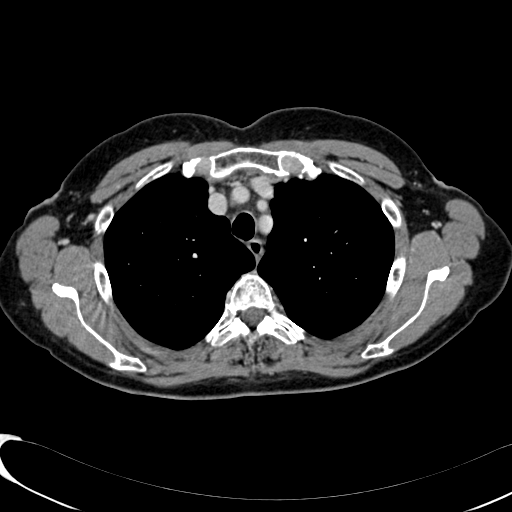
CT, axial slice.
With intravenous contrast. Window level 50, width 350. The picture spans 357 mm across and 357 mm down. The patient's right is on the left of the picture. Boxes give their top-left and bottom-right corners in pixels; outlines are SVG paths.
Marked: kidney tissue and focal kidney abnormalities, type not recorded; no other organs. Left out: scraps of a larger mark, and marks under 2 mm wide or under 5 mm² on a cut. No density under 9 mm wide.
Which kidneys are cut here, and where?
This slice is about 21 cm above the level of the kidneys and shows no kidney.
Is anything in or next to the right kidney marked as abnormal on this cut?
No.
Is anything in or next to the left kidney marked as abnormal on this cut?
No.